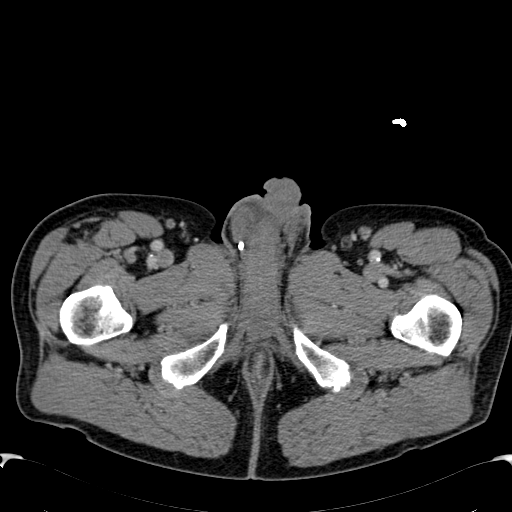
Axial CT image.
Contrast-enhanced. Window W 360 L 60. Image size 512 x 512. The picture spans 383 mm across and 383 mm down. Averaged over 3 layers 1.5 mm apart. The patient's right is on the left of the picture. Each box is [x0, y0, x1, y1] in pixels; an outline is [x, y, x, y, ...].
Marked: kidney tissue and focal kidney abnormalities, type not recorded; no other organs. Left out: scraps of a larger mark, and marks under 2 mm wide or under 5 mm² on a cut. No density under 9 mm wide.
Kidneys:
This slice is about 24 cm below the level of the kidneys and shows no kidney.